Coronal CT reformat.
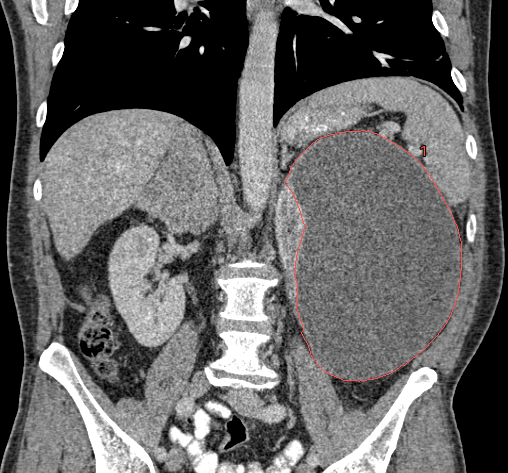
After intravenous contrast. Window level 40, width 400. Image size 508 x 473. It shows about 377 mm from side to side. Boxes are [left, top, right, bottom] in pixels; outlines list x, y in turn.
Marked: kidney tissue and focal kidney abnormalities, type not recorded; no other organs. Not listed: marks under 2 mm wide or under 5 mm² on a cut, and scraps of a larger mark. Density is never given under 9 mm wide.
Right kidney [108, 225, 188, 349]. Left kidney tissue: outline [290, 172, 291, 175, 287, 182, 287, 184, 295, 193, 306, 224, 306, 231, 299, 251, 296, 270, 296, 276, 299, 282, 298, 308, 306, 330, 303, 332, 296, 320, 290, 301, 283, 260, 281, 258, 281, 253, 279, 251, 275, 236, 275, 210, 281, 195, 285, 178].
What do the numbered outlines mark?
1. Lesion of the left kidney, 184 by 130 mm, average density 15 HU, hypodense to the adjacent parenchyma (75 HU).